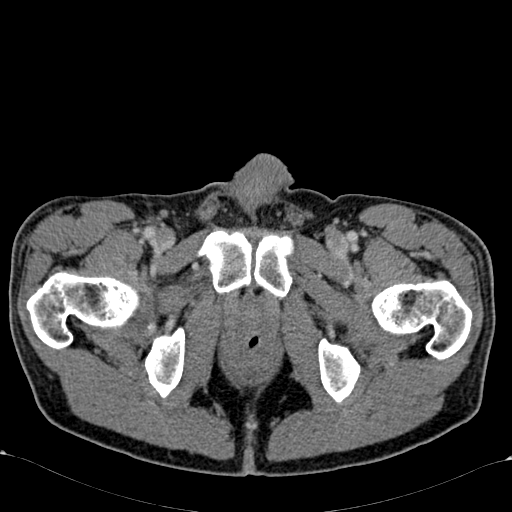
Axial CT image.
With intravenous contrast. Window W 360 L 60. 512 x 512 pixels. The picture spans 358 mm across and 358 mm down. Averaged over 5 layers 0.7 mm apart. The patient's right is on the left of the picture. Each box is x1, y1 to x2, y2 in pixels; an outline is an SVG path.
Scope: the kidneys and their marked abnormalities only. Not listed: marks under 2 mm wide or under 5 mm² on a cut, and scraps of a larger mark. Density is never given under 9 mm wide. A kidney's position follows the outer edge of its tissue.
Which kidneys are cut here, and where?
This slice is about 20 cm below the level of the kidney and shows no kidney.
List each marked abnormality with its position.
None.